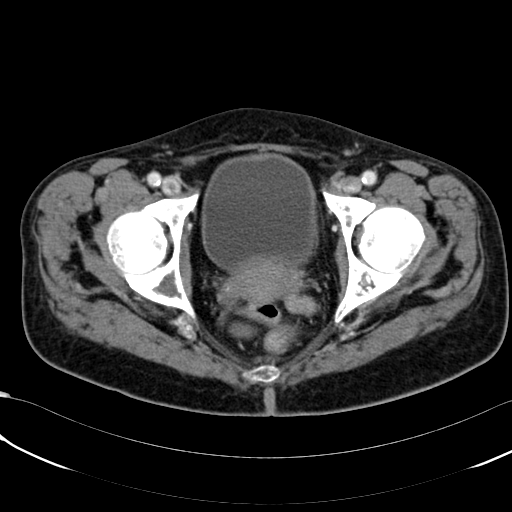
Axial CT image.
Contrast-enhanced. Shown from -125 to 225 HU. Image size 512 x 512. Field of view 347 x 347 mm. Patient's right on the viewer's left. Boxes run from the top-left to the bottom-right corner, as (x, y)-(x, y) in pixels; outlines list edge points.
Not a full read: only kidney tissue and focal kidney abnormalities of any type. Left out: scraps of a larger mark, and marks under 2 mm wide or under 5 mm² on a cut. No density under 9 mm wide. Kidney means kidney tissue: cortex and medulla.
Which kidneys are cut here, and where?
The slice lies below the level of the kidneys, by roughly 14 cm; no kidney tissue is cut.
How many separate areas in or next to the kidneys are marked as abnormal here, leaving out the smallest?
None.